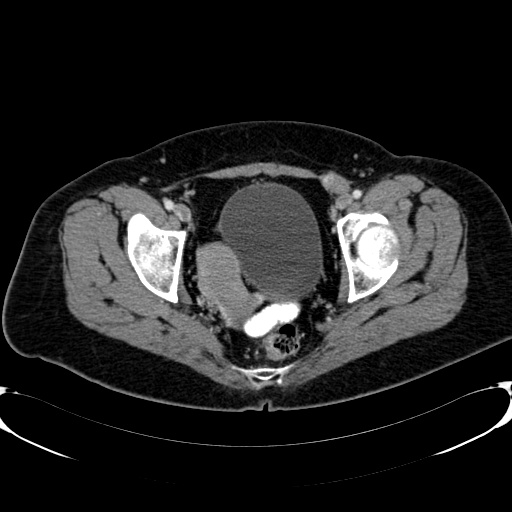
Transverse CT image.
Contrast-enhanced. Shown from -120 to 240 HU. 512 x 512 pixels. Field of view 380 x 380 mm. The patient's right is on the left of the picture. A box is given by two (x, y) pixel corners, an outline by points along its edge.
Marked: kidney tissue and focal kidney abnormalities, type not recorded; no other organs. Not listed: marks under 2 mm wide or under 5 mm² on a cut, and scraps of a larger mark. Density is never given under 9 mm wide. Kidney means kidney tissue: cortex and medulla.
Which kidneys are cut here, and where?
No kidney is on this slice, which lies roughly 13 cm below the level of the kidney.
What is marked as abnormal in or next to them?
None.